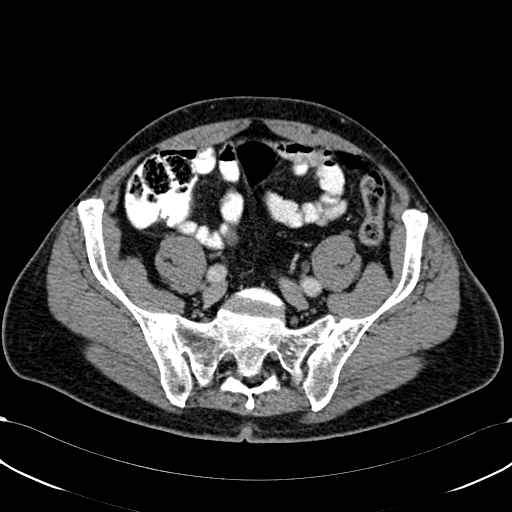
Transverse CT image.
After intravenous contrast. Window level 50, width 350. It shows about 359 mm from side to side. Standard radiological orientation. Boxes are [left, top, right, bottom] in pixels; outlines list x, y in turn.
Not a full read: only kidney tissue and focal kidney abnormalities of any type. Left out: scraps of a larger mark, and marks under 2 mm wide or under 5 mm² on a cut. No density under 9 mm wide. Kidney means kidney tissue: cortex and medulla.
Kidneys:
This slice is about 7 cm below the level of the kidneys and shows no kidney.